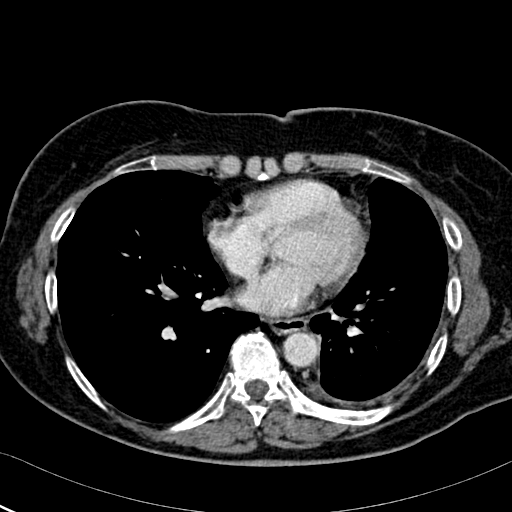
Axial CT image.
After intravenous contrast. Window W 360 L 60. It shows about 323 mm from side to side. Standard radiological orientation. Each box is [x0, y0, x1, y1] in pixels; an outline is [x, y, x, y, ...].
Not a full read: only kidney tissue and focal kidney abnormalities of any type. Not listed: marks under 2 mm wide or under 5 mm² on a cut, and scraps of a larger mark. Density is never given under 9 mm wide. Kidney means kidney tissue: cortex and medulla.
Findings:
The slice lies above the level of the kidneys, by about 10 cm; no kidney tissue is cut.